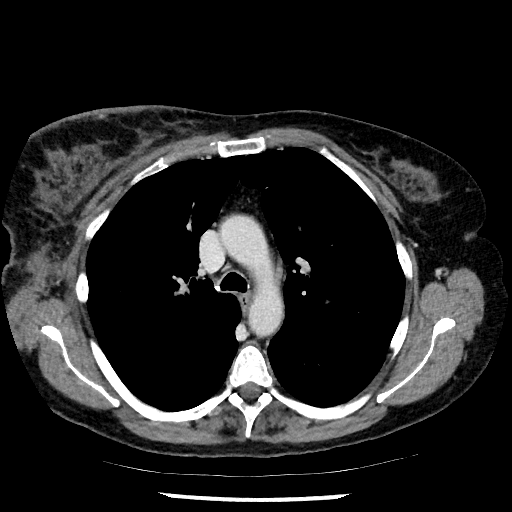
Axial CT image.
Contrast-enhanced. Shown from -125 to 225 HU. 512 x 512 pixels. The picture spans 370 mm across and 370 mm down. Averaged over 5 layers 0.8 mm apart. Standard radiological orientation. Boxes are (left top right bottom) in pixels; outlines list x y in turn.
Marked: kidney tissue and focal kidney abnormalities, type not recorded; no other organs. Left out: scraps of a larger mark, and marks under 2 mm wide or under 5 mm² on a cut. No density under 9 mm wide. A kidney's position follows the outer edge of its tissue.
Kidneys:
No kidney is on this slice, which lies about 18 cm above the level of the kidneys.